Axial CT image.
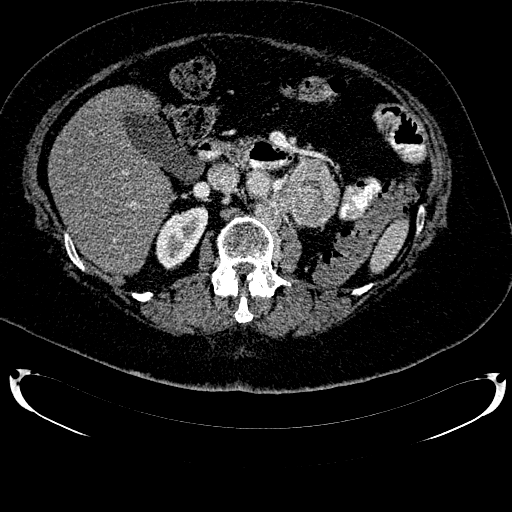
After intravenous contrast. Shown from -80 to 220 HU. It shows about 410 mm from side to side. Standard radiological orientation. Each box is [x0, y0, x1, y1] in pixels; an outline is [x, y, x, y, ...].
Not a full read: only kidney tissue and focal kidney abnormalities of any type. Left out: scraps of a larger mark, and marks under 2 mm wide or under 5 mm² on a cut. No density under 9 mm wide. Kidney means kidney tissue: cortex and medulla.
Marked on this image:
Right kidney [155, 207, 209, 269]. No left kidney on this image.
The right kidney shows no marked focal abnormality here.